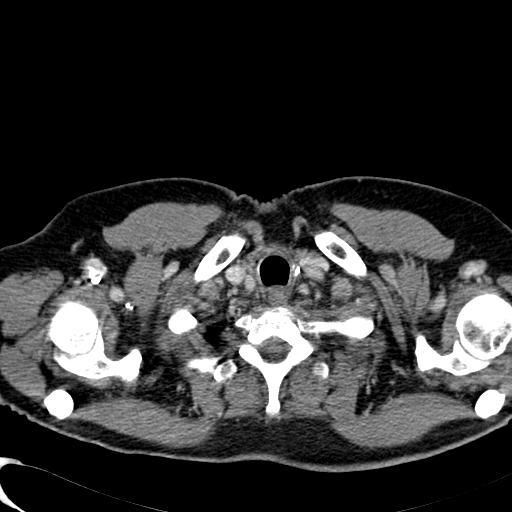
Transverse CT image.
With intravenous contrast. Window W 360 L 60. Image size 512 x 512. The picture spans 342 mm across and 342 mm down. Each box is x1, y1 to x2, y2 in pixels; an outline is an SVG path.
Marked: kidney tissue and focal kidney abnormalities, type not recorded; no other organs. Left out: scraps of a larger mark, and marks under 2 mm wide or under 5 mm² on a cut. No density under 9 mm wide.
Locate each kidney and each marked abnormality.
This slice is roughly 27 cm above the level of the kidneys and shows no kidney.